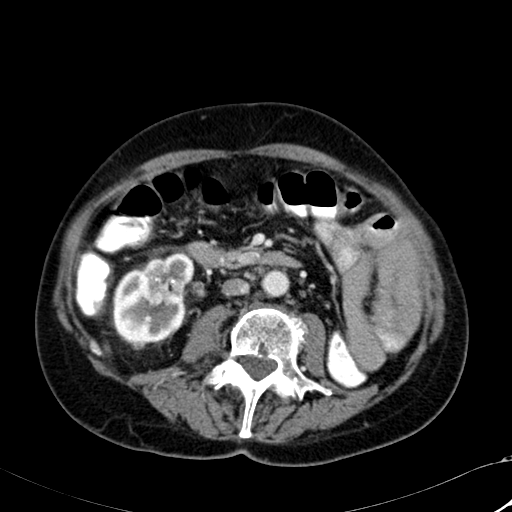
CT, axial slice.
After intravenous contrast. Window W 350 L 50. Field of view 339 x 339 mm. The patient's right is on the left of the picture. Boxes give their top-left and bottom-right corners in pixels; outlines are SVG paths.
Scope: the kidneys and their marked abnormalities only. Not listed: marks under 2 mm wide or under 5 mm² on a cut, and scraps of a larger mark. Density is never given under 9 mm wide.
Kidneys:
Right kidney tissue: x1=112 y1=252 x2=196 y2=347, cut through its lower pole. The left renal fossa holds no kidney.
No focal abnormality is recorded in the right kidney on this cut.